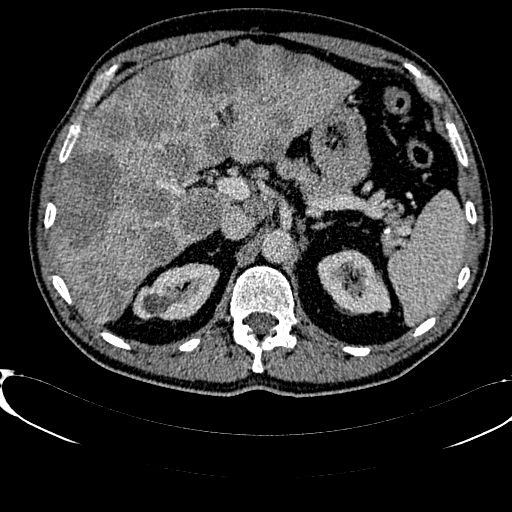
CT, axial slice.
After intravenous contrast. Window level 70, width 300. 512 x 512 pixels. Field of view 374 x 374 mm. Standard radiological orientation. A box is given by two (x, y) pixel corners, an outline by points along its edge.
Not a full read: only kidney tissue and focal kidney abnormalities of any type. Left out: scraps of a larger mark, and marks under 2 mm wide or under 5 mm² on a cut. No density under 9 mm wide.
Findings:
Right kidney tissue: (132, 262)-(221, 322), at the level of its upper third. Left kidney tissue: (316, 249)-(392, 315); the slice crosses its upper third.
The right kidney has a lesion of 21 mm, posterolateral part, at (142, 292)-(172, 315); about 20 HU inside, hypodense to the adjacent parenchyma (110 HU).
The left kidney shows no marked lesion here.